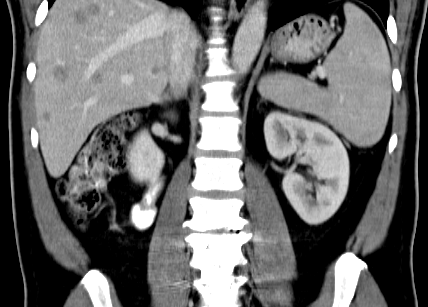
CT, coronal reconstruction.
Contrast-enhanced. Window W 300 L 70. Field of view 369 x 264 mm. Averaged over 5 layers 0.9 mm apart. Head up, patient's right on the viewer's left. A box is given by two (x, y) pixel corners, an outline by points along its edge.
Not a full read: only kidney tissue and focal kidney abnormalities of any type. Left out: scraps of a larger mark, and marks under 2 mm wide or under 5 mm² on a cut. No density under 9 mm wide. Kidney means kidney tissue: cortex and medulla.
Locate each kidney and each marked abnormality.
Right kidney tissue: (126, 130)-(166, 183). Left kidney (262, 109)-(351, 228).
The right kidney shows no marked focal abnormality here.